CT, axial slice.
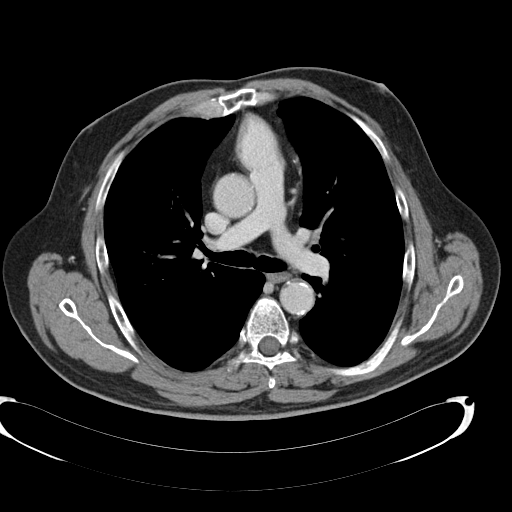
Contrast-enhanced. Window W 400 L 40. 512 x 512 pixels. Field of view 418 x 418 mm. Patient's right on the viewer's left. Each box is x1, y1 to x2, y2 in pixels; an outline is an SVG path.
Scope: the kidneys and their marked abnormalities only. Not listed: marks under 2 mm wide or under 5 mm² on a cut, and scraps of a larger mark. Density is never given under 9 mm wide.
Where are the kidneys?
This slice is roughly 17 cm above the level of the kidneys and shows no kidney.
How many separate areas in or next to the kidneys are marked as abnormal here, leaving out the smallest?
None.